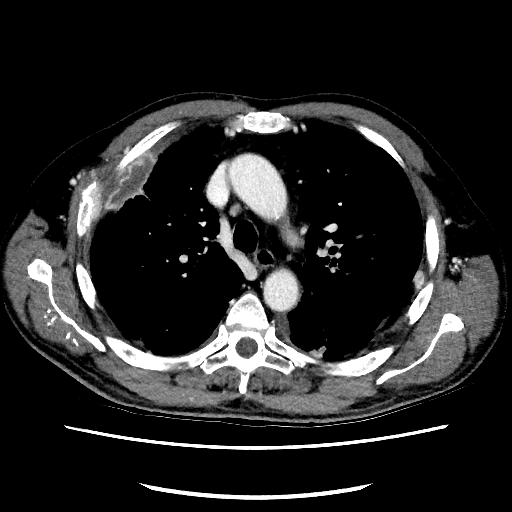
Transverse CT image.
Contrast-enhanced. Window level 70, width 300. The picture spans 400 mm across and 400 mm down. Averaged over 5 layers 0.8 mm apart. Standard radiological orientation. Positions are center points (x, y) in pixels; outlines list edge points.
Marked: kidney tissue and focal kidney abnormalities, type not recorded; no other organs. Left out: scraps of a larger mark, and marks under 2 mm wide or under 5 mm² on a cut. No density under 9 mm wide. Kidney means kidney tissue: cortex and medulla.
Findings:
No kidney is on this slice, which lies about 16 cm above the level of the kidneys.